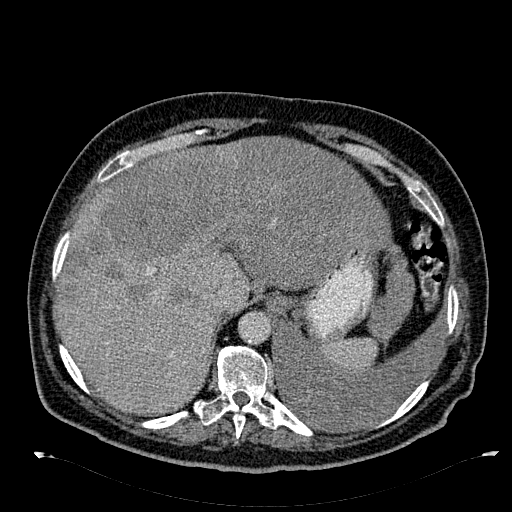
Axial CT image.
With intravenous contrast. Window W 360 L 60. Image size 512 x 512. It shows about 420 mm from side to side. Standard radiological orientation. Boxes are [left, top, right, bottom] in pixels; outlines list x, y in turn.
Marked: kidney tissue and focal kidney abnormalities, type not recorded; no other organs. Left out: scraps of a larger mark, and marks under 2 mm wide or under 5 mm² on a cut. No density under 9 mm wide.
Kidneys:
This slice is about 5 cm above the level of the kidneys and shows no kidney.